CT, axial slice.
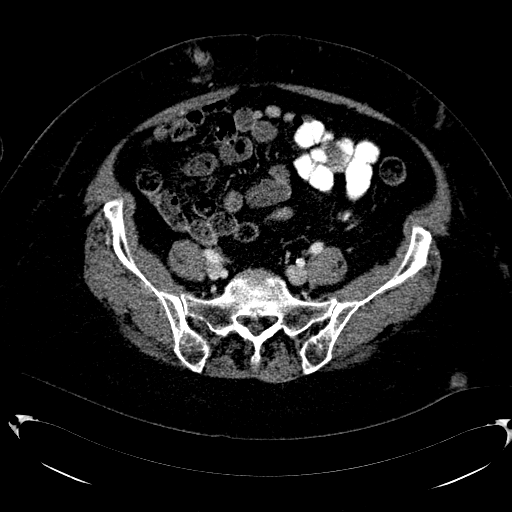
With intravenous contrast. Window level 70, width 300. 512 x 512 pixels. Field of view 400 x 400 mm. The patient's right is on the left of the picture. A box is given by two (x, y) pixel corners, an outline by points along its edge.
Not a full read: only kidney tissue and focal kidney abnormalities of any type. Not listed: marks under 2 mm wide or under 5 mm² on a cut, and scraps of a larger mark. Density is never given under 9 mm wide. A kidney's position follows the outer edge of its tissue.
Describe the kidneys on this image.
No kidney is on this slice, which lies roughly 5 cm below the level of the kidneys.